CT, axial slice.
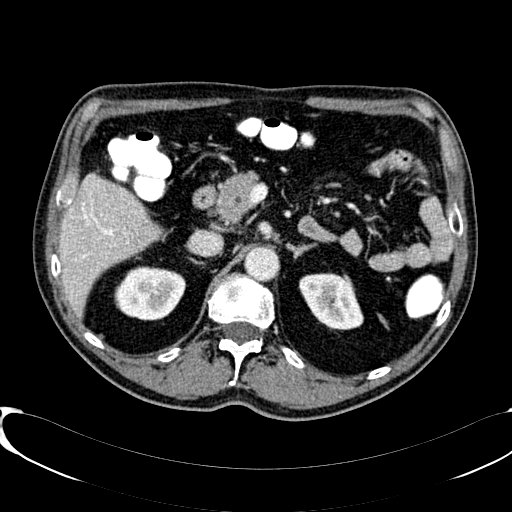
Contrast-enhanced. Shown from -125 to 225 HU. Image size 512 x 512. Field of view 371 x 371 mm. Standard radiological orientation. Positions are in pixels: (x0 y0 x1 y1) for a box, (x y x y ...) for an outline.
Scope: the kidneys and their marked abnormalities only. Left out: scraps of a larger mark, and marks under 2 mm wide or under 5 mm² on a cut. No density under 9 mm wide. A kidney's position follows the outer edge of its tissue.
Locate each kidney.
Right kidney (114 266 187 322); the slice crosses its upper third. The left renal parenchyma is at (297 273 365 332), at the level of its upper third.
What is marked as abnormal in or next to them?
No abnormality is recorded in either kidney on this cut.